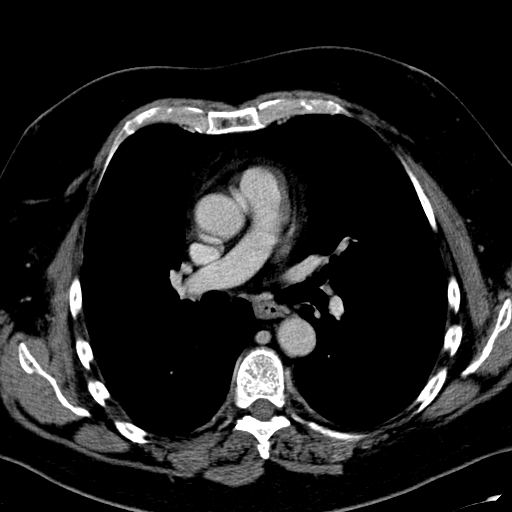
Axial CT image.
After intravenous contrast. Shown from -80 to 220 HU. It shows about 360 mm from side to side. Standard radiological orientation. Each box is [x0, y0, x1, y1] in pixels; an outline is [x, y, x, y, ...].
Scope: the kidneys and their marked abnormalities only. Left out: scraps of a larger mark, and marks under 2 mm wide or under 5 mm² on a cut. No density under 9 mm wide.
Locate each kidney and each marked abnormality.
The slice lies above the level of the kidneys, by roughly 15 cm; no kidney tissue is cut.